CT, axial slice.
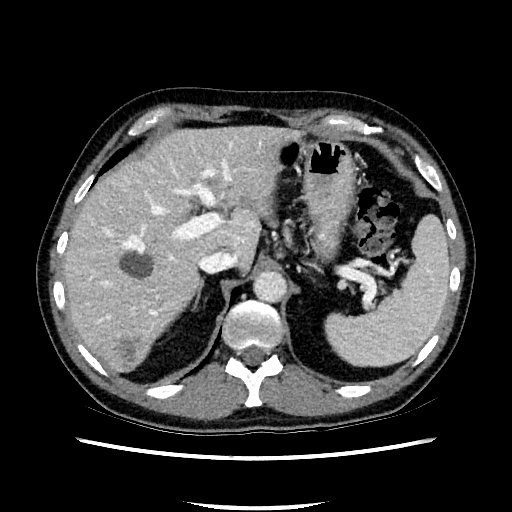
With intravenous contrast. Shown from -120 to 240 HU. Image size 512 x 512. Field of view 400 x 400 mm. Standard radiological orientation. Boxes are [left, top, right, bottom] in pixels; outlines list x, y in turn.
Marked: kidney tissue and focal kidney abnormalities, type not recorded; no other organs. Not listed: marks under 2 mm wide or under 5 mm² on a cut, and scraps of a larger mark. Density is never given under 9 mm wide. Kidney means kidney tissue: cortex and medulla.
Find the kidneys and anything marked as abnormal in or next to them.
No kidney is on this slice, which lies less than 3 cm above the level of the kidneys.